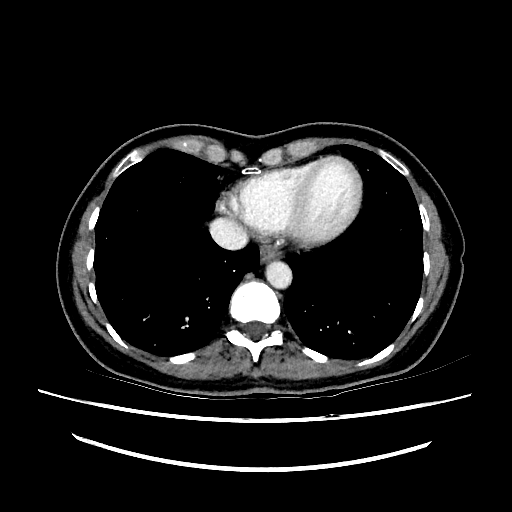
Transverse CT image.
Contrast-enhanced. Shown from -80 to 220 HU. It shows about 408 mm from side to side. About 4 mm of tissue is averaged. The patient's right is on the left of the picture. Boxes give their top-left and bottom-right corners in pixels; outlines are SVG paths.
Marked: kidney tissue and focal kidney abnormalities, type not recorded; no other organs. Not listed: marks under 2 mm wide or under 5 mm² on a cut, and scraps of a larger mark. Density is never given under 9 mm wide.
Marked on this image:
No kidney is on this slice, which lies about 4 cm above the level of the kidneys.